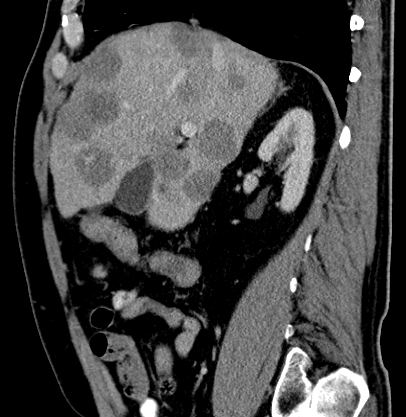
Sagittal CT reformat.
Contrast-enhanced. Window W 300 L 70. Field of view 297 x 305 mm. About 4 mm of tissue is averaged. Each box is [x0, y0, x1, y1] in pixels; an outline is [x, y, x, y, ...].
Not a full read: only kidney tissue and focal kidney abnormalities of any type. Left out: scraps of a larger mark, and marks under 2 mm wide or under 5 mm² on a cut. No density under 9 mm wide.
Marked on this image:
Right kidney tissue: outline [295, 106, 299, 106, 304, 109, 312, 119, 314, 128, 313, 156, 308, 181, 303, 196, 294, 209, 286, 210, 282, 207, 281, 204, 284, 185, 283, 183, 285, 173, 288, 168, 285, 158, 292, 152, 292, 150, 287, 150, 285, 153, 277, 156, 271, 162, 264, 162, 258, 155, 258, 151, 267, 135, 276, 126, 282, 117].